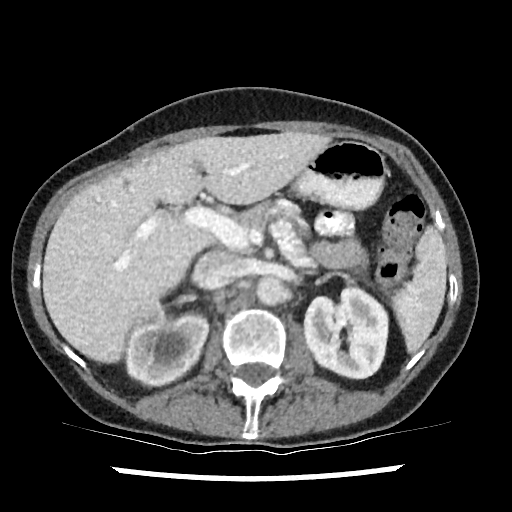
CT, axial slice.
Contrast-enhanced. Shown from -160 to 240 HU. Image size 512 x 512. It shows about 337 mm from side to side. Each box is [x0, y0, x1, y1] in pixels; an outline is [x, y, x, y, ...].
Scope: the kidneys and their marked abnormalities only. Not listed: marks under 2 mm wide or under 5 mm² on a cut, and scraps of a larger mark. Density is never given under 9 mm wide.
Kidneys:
Right kidney tissue: [126, 300, 212, 388]; the slice crosses its upper third. Left kidney tissue: [302, 287, 391, 382].
No focal abnormality is marked in either kidney on this image.